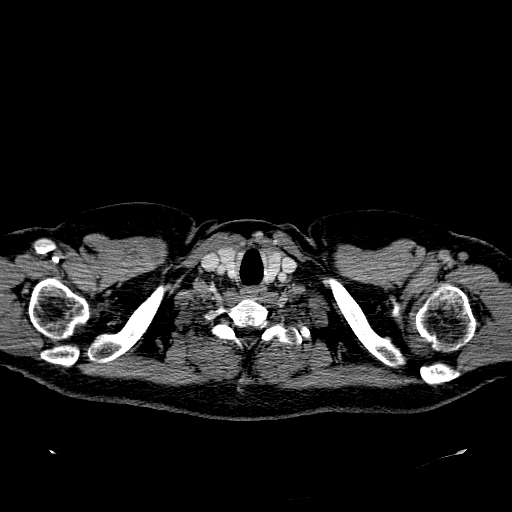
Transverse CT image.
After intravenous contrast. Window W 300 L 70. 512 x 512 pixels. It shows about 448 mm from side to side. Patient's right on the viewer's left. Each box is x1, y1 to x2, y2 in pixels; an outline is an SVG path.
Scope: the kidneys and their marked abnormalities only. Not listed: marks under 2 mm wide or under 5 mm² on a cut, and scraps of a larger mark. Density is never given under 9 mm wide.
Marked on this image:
This slice is roughly 30 cm above the level of the kidneys and shows no kidney.